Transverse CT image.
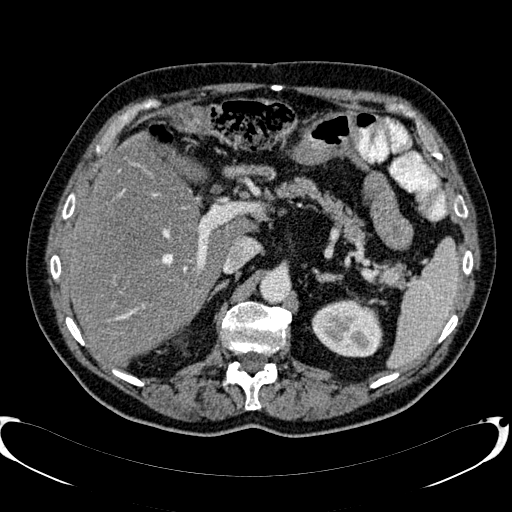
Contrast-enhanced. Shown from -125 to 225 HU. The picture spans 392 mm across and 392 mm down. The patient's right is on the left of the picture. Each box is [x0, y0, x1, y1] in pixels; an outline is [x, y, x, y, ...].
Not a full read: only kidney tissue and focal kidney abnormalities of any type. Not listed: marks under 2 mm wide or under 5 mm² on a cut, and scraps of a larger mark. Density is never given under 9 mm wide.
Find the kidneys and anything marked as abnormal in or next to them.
Right kidney [169, 332, 186, 348]. Left kidney [310, 297, 385, 359], at the level of its upper pole.
No focal abnormality is marked in either kidney on this image.